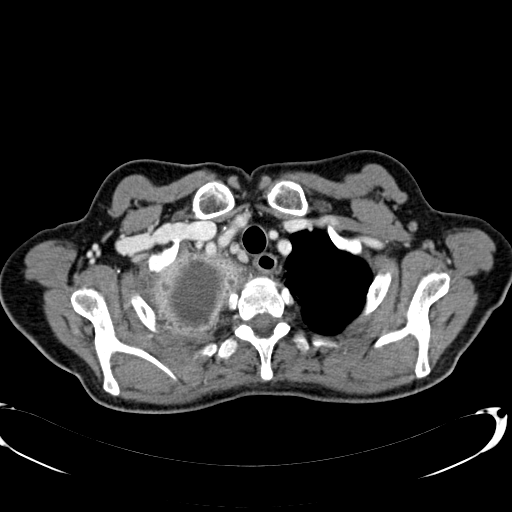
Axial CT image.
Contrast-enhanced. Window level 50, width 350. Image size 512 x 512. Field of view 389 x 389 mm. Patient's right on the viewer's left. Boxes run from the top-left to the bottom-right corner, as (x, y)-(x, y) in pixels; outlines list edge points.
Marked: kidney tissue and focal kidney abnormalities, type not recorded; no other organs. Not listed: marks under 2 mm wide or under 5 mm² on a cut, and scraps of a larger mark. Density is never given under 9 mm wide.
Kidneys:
This slice is about 25 cm above the level of the kidney and shows no kidney.